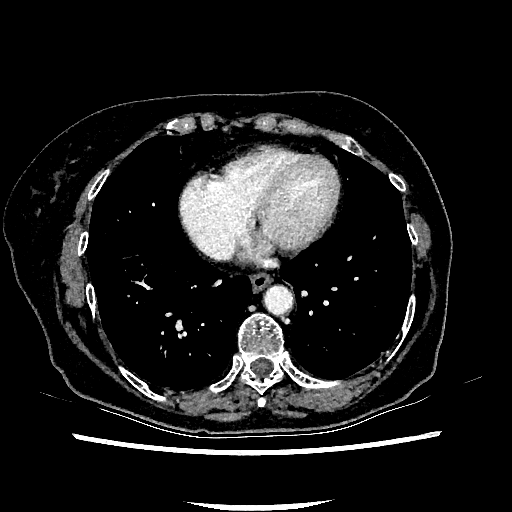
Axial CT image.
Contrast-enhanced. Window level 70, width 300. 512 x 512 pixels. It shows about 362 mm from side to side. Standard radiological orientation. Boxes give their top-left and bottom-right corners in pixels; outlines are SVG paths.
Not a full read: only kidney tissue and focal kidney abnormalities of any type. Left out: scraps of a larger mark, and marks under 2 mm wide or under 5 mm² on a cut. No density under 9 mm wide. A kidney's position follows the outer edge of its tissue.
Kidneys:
No kidney is on this slice, which lies roughly 8 cm above the level of the kidneys.